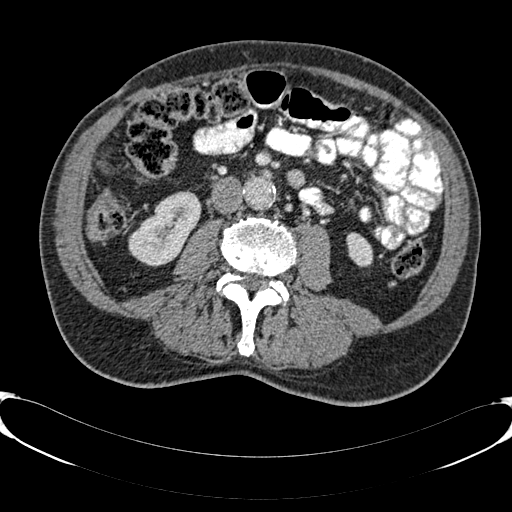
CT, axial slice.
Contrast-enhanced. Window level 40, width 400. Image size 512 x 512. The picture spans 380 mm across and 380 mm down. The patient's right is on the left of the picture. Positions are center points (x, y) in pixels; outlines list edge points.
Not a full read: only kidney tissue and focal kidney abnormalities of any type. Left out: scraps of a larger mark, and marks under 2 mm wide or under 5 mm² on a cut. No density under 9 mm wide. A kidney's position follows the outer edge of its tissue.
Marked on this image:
Right kidney tissue: outline (179, 192) (192, 192) (200, 199) (201, 216) (199, 218) (198, 223) (186, 238) (179, 254) (173, 260) (163, 265) (146, 265) (137, 259) (130, 252) (128, 247) (130, 234) (142, 223) (146, 216) (154, 213) (158, 204), at the level of its lower pole. Left kidney tissue: outline (349, 233) (358, 233) (362, 238) (368, 242) (374, 253) (374, 262) (372, 264) (368, 266) (358, 266) (356, 265) (349, 249) (349, 244) (348, 243), at the level of its lower pole.
No focal lesion is recorded in either kidney on this cut.